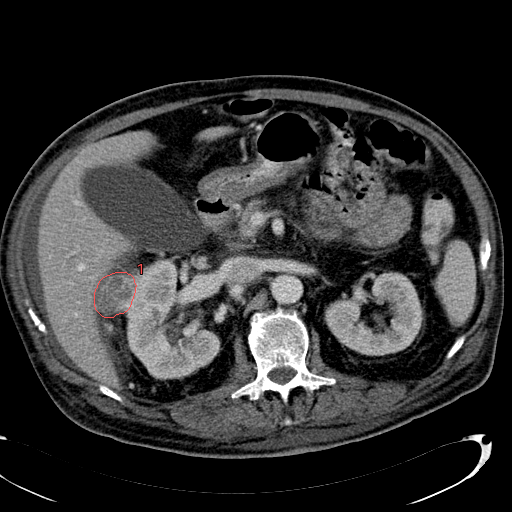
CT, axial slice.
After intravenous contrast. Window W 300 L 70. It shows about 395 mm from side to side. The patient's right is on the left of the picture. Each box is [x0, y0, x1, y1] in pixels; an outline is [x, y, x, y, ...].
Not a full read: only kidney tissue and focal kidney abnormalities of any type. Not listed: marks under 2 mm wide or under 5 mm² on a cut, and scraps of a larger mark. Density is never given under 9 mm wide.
Right kidney tissue: outline [163, 259, 169, 259, 174, 263, 176, 267, 176, 274, 178, 275, 176, 277, 176, 292, 174, 302, 172, 303, 169, 314, 167, 315, 167, 318, 162, 324, 165, 328, 167, 340, 169, 341, 171, 348, 178, 350, 181, 346, 187, 347, 191, 345, 192, 342, 200, 336, 201, 331, 209, 331, 214, 333, 218, 337, 220, 343, 219, 353, 206, 366, 199, 368, 196, 372, 192, 373, 191, 375, 181, 378, 170, 378, 169, 380, 158, 380, 157, 378, 150, 375, 143, 363, 132, 353, 130, 348, 128, 347, 128, 319, 125, 312, 130, 304, 134, 292, 134, 281, 136, 281, 139, 278, 141, 272, 145, 268, 151, 266, 152, 264, 158, 261, 162, 261]. Left kidney tissue: [323, 270, 425, 358].
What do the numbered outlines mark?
1. The right kidney has an abnormality of 3.7 x 2.9 cm, anterolateral part, about 60 HU inside, darker than the nearby kidney tissue (about 110 HU).